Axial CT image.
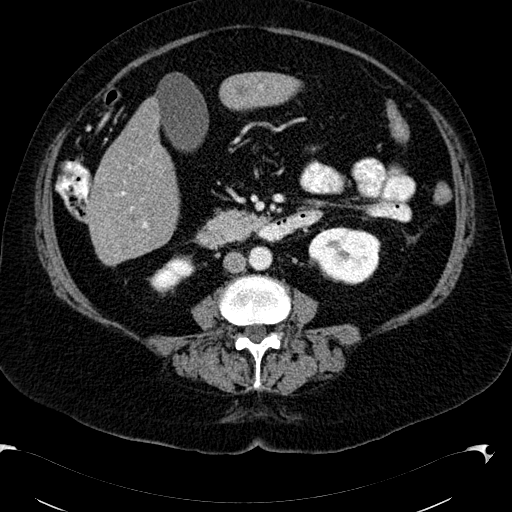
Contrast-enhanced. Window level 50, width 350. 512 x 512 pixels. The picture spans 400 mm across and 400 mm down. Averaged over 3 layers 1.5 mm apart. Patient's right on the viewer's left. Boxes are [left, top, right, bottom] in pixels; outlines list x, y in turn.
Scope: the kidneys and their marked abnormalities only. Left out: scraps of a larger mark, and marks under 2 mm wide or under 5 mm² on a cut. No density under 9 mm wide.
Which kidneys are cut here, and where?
The right renal parenchyma is at [152, 258, 195, 293], cut through its lower third. Left kidney [307, 226, 382, 285], cut through its lower third.
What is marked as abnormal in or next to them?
No focal abnormality is marked in either kidney on this image.